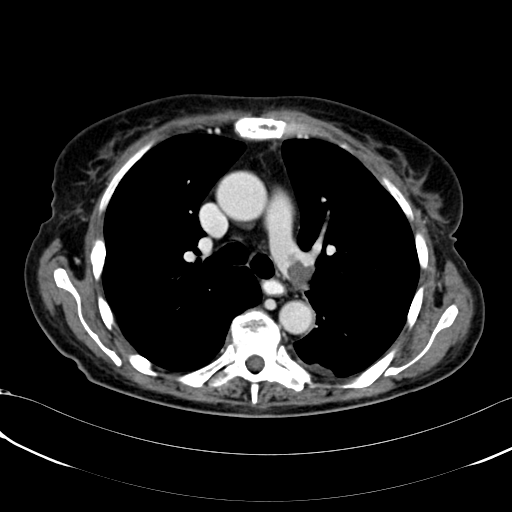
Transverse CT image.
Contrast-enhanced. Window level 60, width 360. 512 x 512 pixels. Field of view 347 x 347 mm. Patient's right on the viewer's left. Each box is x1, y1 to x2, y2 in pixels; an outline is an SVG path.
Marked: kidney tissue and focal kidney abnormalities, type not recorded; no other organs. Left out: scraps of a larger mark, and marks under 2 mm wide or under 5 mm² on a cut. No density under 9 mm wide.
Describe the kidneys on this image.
This slice is roughly 13 cm above the level of the kidneys and shows no kidney.